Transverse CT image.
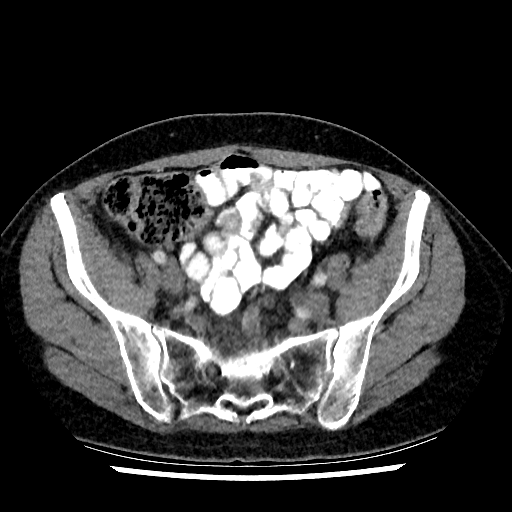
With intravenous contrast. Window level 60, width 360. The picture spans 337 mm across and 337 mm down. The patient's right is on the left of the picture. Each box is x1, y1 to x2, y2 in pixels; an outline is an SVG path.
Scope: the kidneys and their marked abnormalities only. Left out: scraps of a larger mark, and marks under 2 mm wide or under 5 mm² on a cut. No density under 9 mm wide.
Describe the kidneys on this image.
The slice lies below the level of the kidneys, by about 9 cm; no kidney tissue is cut.